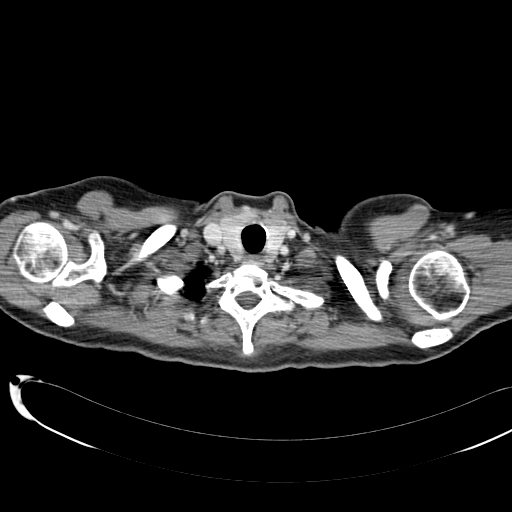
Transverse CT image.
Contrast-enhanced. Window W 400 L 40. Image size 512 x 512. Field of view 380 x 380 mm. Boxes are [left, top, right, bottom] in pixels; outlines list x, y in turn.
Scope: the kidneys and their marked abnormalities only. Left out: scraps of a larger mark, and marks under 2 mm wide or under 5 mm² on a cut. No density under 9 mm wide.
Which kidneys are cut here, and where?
This slice is about 25 cm above the level of the kidneys and shows no kidney.
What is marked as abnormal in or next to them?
None.